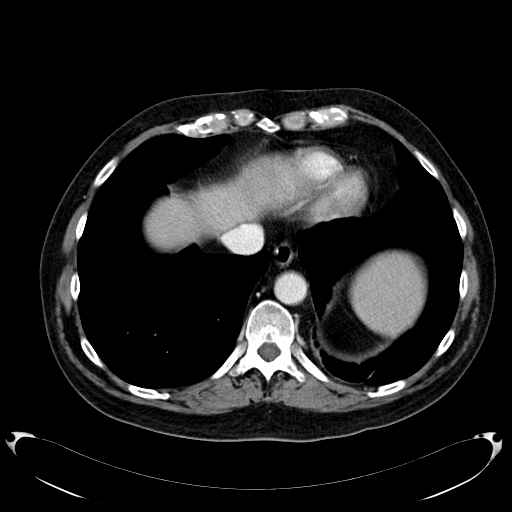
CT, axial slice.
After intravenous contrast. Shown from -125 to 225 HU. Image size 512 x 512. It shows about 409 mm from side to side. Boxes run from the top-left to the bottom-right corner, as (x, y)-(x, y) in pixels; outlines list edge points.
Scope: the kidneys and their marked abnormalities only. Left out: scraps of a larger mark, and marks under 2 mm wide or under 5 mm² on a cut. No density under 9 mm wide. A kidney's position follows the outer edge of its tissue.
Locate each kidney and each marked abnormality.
No kidney is on this slice, which lies less than 3 cm above the level of the kidneys.